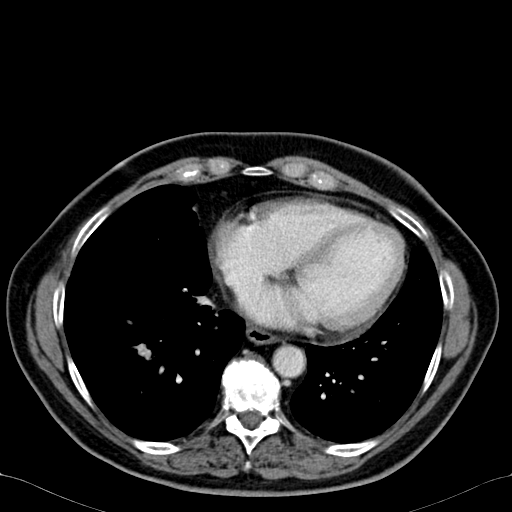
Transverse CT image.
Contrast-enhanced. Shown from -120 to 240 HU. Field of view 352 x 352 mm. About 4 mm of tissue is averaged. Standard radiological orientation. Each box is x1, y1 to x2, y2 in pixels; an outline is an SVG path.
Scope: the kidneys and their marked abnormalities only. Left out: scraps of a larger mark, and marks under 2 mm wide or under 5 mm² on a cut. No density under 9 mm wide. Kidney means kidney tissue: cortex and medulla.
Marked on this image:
No kidney is on this slice, which lies about 9 cm above the level of the kidney.